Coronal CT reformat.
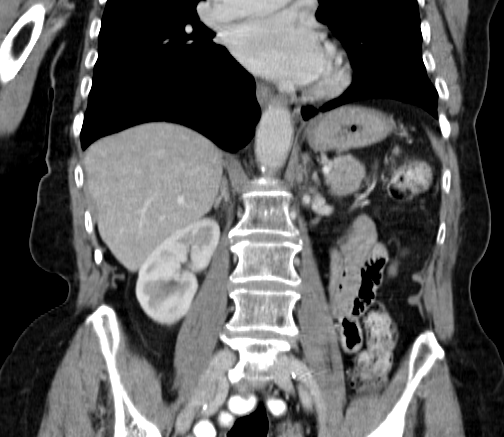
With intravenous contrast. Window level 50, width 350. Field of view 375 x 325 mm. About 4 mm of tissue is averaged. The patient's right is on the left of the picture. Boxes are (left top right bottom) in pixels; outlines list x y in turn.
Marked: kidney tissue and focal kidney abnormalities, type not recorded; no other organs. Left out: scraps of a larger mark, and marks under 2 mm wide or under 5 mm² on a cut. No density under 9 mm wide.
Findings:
The right renal parenchyma is at (134 216 222 326). The left kidney is not seen on this cut.
No focal abnormality is marked in the right kidney on this image.